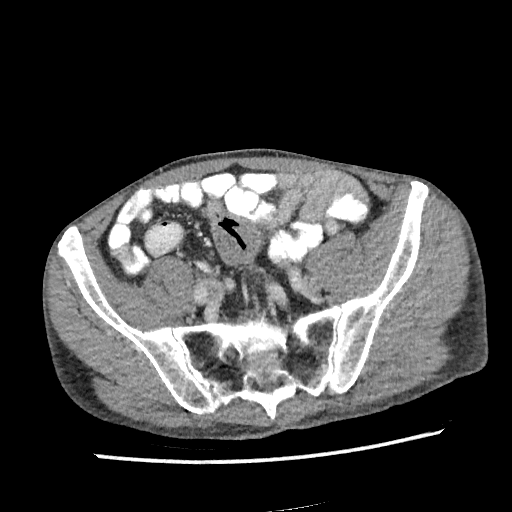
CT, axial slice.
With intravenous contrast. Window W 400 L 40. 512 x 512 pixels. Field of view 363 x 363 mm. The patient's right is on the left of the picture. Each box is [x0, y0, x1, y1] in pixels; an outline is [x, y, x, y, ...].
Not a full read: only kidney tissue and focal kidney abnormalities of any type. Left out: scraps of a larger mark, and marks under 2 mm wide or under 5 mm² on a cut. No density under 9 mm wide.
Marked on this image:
This slice is about 6 cm below the level of the kidneys and shows no kidney.